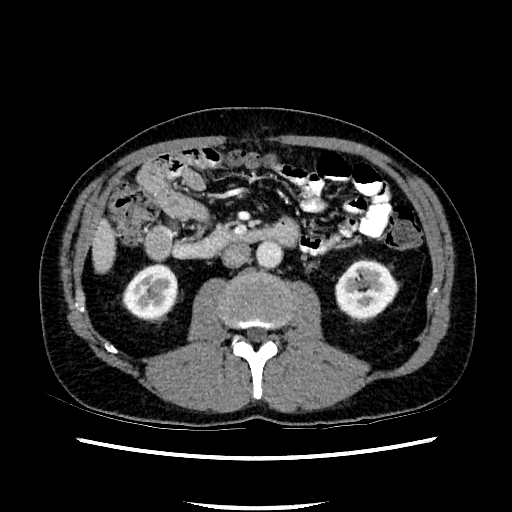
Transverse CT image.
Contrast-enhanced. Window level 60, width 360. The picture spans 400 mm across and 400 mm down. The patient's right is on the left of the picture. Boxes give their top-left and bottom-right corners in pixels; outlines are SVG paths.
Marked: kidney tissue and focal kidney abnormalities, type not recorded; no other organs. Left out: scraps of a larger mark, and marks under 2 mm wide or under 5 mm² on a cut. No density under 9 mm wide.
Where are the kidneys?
Right kidney x1=122 y1=263 x2=180 y2=323, at the level of its lower third. Left kidney tissue: x1=333 y1=258 x2=400 y2=322, at the level of its lower third.
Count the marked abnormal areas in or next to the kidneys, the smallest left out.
None.
No focal abnormality is recorded in either kidney on this cut.